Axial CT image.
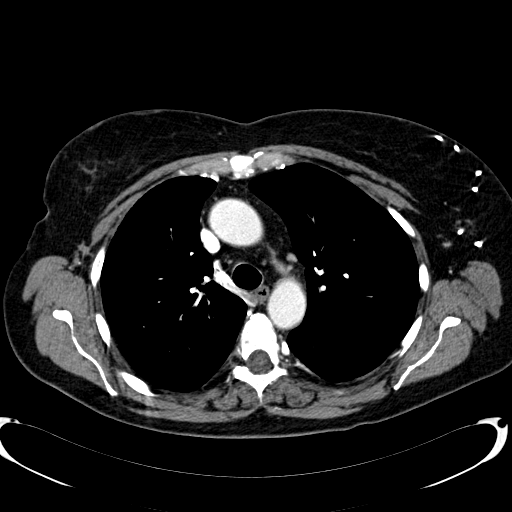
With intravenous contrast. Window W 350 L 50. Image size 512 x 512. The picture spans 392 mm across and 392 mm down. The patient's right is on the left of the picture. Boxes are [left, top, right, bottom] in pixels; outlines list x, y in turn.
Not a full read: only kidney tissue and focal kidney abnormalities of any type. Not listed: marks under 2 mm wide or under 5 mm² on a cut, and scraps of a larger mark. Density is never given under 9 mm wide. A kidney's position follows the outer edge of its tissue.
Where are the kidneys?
The slice lies above the level of the kidneys, by about 20 cm; no kidney tissue is cut.
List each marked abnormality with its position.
None.